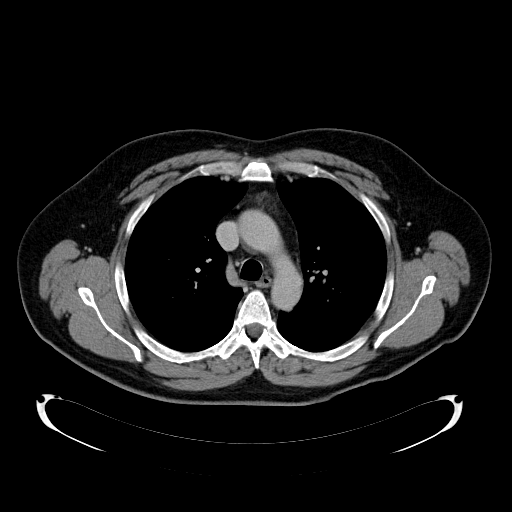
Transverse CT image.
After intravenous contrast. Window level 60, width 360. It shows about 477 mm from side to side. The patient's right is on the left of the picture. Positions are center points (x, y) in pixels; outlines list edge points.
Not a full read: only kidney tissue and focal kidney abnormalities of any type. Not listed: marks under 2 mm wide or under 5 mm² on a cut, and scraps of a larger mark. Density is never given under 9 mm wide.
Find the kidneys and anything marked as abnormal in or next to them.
No kidney is on this slice, which lies about 18 cm above the level of the kidneys.